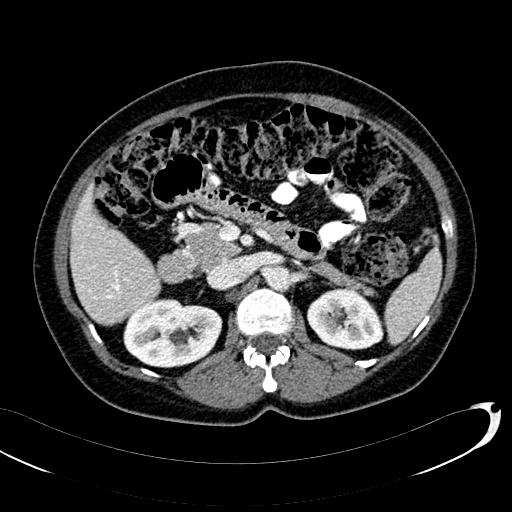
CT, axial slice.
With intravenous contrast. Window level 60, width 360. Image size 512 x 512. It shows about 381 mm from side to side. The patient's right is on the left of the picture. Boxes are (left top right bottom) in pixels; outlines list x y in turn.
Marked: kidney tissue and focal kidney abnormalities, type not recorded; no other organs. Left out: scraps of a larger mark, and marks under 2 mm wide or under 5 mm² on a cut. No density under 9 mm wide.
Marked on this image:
Right kidney tissue: outline (163 300 175 300 179 302 183 308 184 306 202 306 203 308 214 310 218 314 222 321 222 328 218 337 216 338 214 347 211 349 210 352 200 357 198 360 192 361 191 363 182 364 179 367 152 367 142 363 139 359 137 359 128 351 125 345 125 329 126 325 128 324 130 316 141 306 150 304 151 302). Left kidney tissue: outline (339 289 353 290 354 292 359 293 361 296 363 296 370 302 372 307 378 314 380 323 382 324 382 340 368 348 348 350 345 348 332 347 331 345 325 343 310 327 309 322 307 320 307 311 309 309 309 306 323 294 331 292 332 290); the slice crosses its upper third.
No focal abnormality is marked in either kidney on this image.